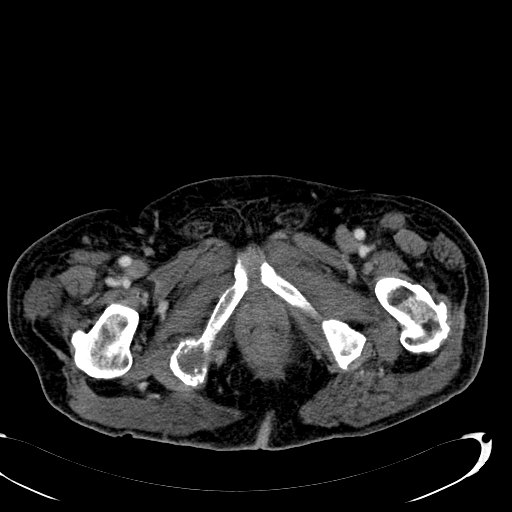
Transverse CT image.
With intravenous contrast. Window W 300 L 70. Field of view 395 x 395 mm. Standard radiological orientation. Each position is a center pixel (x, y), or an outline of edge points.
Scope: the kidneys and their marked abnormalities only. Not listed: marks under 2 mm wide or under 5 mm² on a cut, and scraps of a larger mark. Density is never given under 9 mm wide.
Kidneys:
This slice is roughly 16 cm below the level of the kidneys and shows no kidney.